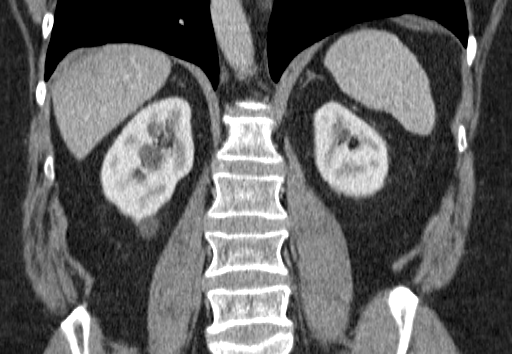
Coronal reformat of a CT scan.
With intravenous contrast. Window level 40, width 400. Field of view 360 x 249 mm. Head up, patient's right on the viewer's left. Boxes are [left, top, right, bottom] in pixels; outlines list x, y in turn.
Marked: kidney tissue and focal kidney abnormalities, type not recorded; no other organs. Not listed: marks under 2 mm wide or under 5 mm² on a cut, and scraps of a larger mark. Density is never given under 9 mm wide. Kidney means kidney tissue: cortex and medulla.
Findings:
Right kidney tissue: outline [170, 97, 183, 98, 191, 108, 191, 126, 194, 144, 194, 158, 192, 168, 185, 177, 180, 179, 176, 183, 170, 198, 157, 212, 157, 215, 147, 216, 139, 224, 135, 224, 105, 195, 101, 181, 102, 167, 104, 165, 105, 157, 113, 146, 118, 136, 134, 116, 151, 103]. Left kidney [312, 99, 390, 199].
Focal lesion of the right kidney, lower pole, 17 x 14 mm, at [137, 214, 159, 240]; attenuation near 10 HU, lower than the kidney tissue beside it (about 155 HU).
No focal lesion is recorded in the left kidney on this cut.